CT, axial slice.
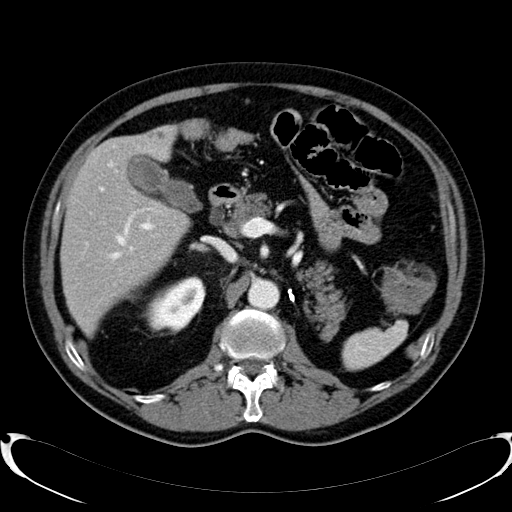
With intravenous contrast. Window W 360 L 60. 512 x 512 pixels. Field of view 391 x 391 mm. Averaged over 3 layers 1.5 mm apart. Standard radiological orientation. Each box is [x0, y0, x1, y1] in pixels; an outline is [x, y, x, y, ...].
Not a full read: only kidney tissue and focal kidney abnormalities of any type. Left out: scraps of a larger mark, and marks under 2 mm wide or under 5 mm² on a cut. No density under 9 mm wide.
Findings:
The right renal parenchyma is at [147, 277, 206, 331], at the level of its upper pole. No left kidney on this image.
No focal abnormality is marked in the right kidney on this image.